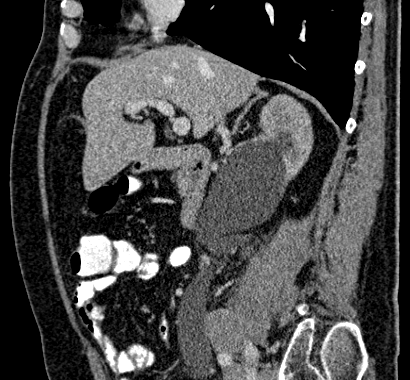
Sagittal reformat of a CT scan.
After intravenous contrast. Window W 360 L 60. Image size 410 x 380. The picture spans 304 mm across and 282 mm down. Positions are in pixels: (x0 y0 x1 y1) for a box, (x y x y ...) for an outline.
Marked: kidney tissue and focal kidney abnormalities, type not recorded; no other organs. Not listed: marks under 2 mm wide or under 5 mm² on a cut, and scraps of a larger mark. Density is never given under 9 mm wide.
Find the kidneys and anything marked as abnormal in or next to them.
Right kidney tissue: (258 92 315 179).
No focal lesion is recorded in the right kidney on this cut.